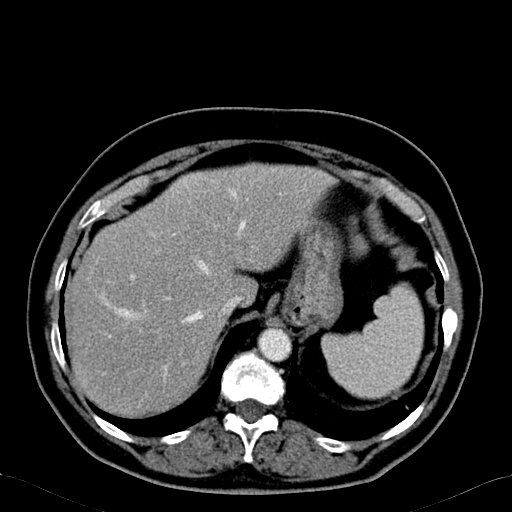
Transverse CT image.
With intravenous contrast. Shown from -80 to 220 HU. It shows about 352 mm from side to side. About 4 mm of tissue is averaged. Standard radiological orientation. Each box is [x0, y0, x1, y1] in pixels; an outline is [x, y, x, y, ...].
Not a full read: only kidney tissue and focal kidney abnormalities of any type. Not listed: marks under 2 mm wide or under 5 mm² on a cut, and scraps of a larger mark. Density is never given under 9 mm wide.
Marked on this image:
The slice lies above the level of the kidney, by about 4 cm; no kidney tissue is cut.